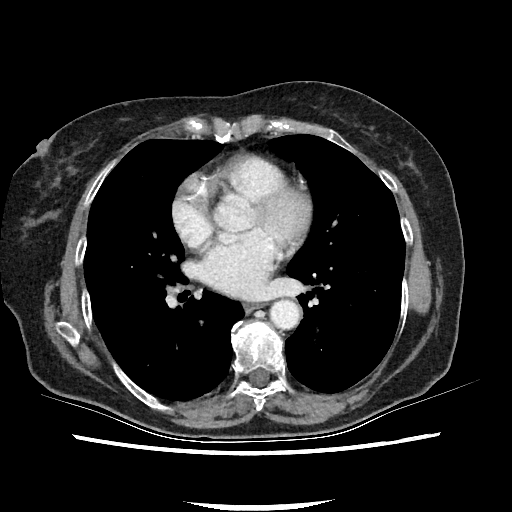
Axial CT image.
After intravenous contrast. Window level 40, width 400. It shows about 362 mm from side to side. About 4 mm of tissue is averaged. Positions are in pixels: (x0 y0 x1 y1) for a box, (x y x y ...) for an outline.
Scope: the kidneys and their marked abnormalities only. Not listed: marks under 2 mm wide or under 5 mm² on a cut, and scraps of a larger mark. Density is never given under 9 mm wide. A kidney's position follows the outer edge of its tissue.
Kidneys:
The slice lies above the level of the kidneys, by about 12 cm; no kidney tissue is cut.